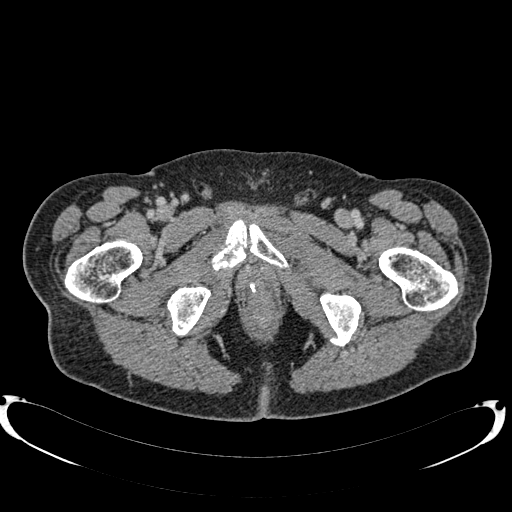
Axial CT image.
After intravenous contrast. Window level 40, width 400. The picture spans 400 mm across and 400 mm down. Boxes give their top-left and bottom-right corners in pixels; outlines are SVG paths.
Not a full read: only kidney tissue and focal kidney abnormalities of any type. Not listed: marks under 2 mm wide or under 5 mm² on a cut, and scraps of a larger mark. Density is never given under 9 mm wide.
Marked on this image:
This slice is roughly 21 cm below the level of the kidneys and shows no kidney.